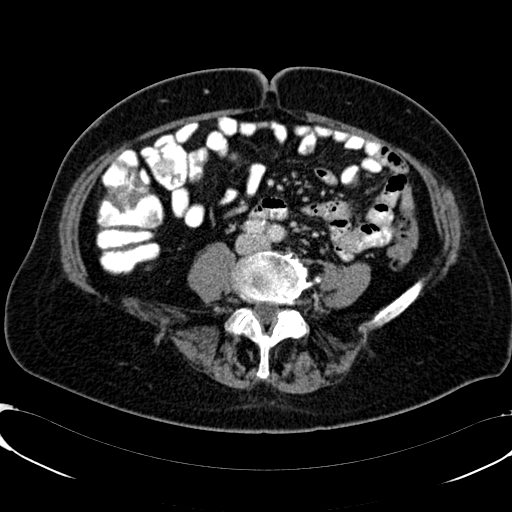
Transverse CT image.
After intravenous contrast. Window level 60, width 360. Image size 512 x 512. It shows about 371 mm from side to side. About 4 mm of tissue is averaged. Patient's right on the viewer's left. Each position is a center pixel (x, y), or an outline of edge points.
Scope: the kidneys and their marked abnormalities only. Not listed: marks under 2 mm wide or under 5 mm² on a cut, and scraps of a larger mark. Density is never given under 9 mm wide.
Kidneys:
No kidney is on this slice, which lies less than 3 cm below the level of the kidneys.